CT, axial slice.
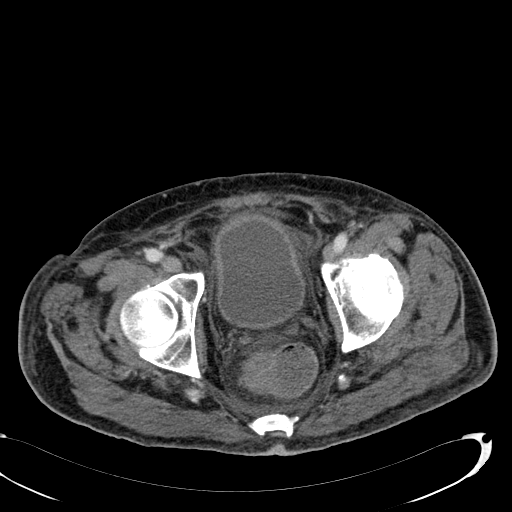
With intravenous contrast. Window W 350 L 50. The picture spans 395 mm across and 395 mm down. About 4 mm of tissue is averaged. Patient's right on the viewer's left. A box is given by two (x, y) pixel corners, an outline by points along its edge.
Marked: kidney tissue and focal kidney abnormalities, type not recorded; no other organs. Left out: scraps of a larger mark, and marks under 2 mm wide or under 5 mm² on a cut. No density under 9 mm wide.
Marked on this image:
This slice is about 11 cm below the level of the kidneys and shows no kidney.